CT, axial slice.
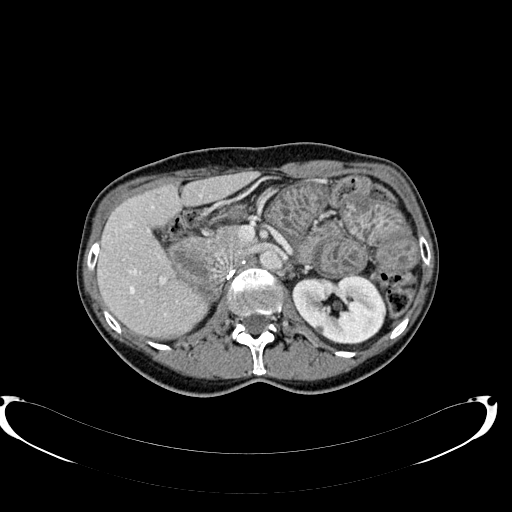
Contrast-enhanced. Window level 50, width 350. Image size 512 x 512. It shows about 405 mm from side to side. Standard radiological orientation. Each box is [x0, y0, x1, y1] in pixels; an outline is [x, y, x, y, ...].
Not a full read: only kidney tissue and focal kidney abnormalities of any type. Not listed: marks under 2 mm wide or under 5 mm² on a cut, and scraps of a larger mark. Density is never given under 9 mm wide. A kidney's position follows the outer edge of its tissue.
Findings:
The right renal fossa holds no kidney. Left kidney tissue: outline [353, 277, 367, 280, 378, 291, 385, 306, 384, 319, 380, 328, 374, 335, 365, 341, 360, 343, 340, 343, 327, 338, 323, 334, 324, 329, 322, 326, 320, 325, 314, 328, 302, 317, 295, 305, 295, 301, 293, 301, 293, 290, 296, 284, 297, 285, 301, 281, 305, 280, 318, 281, 324, 285, 333, 285, 334, 292, 331, 297, 325, 302, 321, 303, 323, 306, 330, 306, 330, 316, 334, 316, 335, 318, 338, 319, 340, 316, 340, 312, 347, 312, 349, 310, 350, 302, 354, 300, 352, 297, 345, 295, 340, 290, 339, 284, 342, 279].
[{"finding": "focal abnormality", "kidney": "left", "site": "posteromedial part", "size": "8 x 7 mm", "location": "[314, 324, 325, 335]"}]